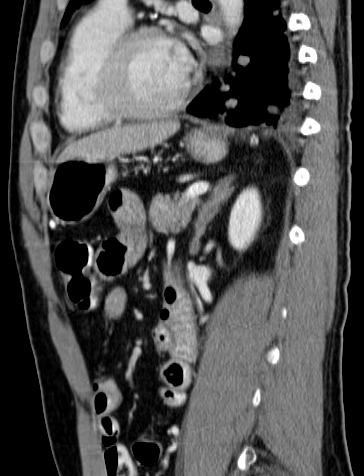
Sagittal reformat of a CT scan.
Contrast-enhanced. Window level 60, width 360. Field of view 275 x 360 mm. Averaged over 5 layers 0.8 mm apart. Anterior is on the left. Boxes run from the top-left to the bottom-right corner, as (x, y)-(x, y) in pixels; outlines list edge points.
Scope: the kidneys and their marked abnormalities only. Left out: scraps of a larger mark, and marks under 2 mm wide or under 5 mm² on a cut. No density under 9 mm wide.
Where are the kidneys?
The left renal parenchyma is at (226, 186)-(263, 252).
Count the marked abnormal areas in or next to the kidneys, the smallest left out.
None.
No abnormality is recorded in the left kidney on this cut.